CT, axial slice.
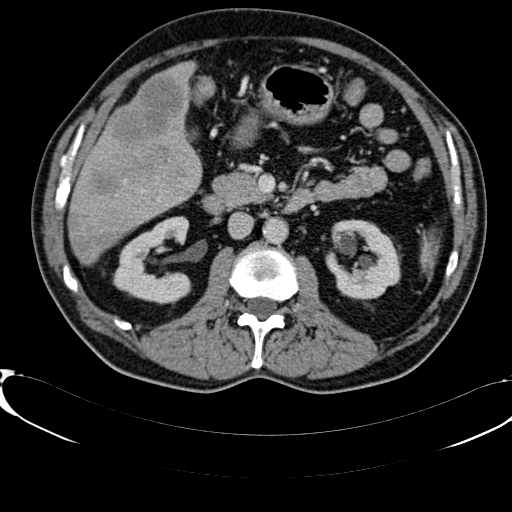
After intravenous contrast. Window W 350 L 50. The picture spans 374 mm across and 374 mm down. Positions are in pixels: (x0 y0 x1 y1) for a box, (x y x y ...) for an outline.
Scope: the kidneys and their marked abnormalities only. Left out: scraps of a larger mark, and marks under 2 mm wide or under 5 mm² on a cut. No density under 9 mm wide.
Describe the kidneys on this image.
Right kidney tissue: outline (173 217 182 217 188 220 189 229 185 240 178 241 174 238 168 238 162 244 153 248 142 262 144 263 145 273 149 275 155 275 157 278 163 278 167 275 172 274 186 275 189 281 188 294 180 298 175 303 155 303 154 301 148 301 144 300 143 298 133 296 132 294 123 290 121 287 120 288 120 290 114 283 114 277 120 265 120 255 122 254 122 251 125 248 125 246 128 245 131 241 135 240 141 234 147 233 148 231 154 229 159 223). Left kidney tissue: outline (342 220 364 220 365 222 371 223 372 225 378 227 381 230 381 232 385 234 387 237 389 237 390 240 393 242 394 248 397 252 400 266 400 278 396 285 388 287 382 296 371 298 370 300 361 300 360 298 346 296 338 289 337 280 335 279 333 273 327 266 326 259 329 253 334 253 337 262 350 274 352 274 355 271 369 270 378 262 378 256 370 249 368 249 366 241 361 237 360 234 333 233 333 227 335 223 341 222).
[{"finding": "area marked in the renal sinus", "kidney": "left", "density": "attenuation near 5 HU, close to water in density, darker than the nearby kidney tissue (about 95 HU)", "notes": "as with every area marked in the sinus, lesion and collecting system are not told apart", "location": "(338 234 358 254)"},
{"finding": "area marked in the renal sinus", "kidney": "left", "location": "(357 254 376 268)"}]
No focal lesion is recorded in the right kidney on this cut.